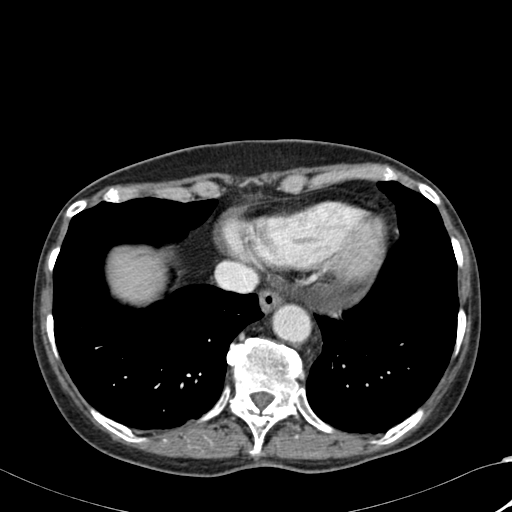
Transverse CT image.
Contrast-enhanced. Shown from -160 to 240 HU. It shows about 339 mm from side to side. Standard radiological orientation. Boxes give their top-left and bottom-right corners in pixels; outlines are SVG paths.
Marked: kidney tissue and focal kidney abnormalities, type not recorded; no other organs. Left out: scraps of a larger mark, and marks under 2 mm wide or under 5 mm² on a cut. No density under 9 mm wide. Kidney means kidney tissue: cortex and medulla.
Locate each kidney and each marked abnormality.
This slice is about 5 cm above the level of the kidney and shows no kidney.